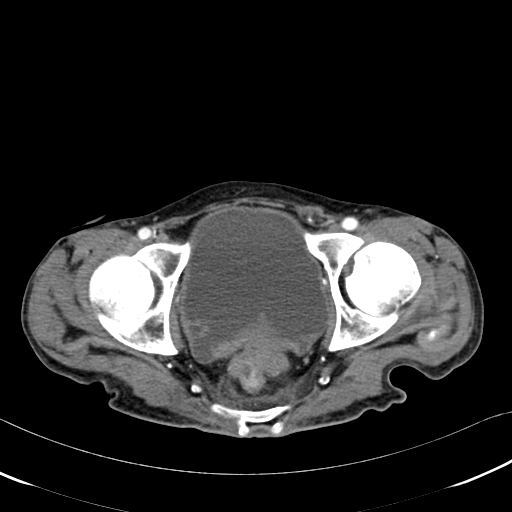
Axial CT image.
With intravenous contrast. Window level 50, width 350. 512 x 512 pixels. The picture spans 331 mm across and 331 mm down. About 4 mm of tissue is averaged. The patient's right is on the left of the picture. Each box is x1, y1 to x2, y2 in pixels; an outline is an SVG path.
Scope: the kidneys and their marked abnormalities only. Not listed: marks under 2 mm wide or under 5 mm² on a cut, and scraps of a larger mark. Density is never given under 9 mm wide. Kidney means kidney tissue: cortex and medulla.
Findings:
The slice lies below the level of the kidneys, by roughly 18 cm; no kidney tissue is cut.